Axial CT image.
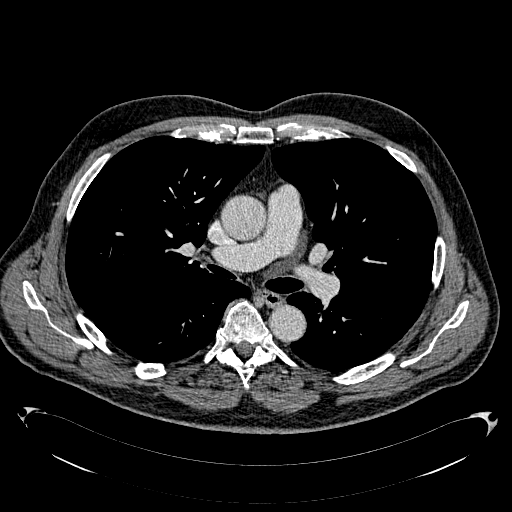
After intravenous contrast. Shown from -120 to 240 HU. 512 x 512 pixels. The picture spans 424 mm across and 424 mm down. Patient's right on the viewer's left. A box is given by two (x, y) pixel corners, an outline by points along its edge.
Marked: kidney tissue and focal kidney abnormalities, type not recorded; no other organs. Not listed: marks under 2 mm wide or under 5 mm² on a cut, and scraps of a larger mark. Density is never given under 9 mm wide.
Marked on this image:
No kidney is on this slice, which lies about 16 cm above the level of the kidney.